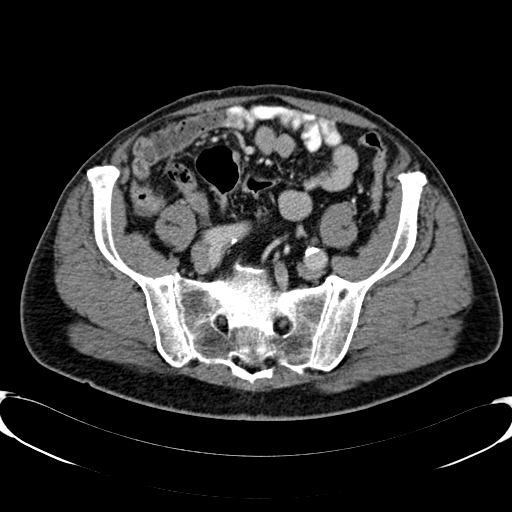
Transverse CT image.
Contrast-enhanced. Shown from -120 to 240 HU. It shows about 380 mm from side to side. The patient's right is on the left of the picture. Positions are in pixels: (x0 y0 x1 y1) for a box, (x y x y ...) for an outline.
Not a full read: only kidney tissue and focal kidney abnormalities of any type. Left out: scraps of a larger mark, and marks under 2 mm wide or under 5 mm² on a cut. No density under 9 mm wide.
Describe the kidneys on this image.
No kidney is on this slice, which lies about 7 cm below the level of the kidneys.